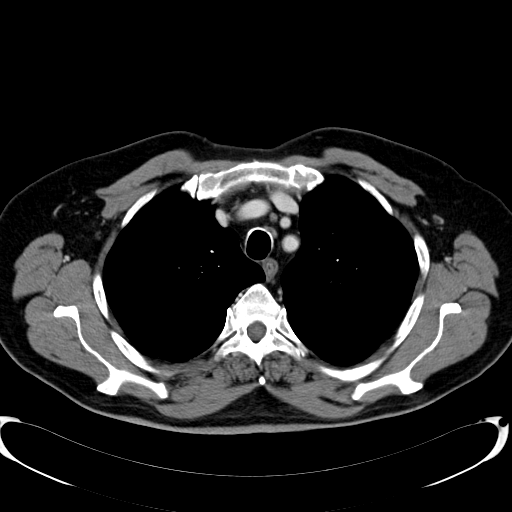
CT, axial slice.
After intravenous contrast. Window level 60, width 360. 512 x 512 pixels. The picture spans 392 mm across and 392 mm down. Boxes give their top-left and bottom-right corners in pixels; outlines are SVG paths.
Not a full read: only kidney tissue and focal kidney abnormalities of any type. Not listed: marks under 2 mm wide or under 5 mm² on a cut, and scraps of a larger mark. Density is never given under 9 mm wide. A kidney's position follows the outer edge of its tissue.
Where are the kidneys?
This slice is about 22 cm above the level of the kidneys and shows no kidney.
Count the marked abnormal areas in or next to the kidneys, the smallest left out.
None.